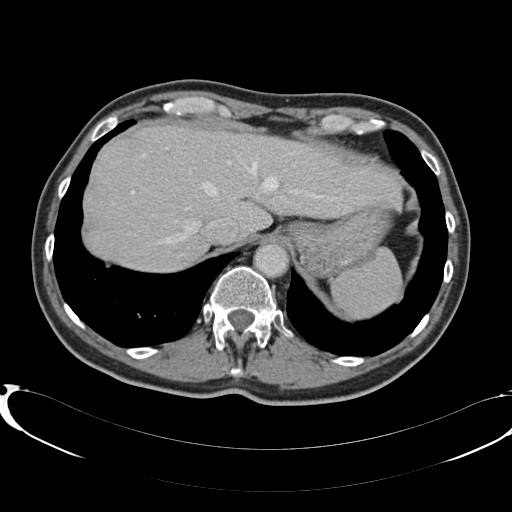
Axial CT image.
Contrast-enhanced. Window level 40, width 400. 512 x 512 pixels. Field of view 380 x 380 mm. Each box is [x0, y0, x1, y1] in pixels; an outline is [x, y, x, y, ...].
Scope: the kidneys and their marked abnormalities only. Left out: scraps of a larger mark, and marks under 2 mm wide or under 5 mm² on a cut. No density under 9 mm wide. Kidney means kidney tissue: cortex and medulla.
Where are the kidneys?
No kidney is on this slice, which lies about 7 cm above the level of the kidney.
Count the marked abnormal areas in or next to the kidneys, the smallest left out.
None.